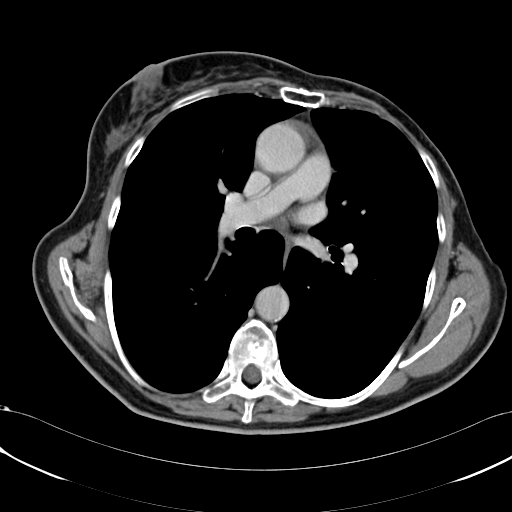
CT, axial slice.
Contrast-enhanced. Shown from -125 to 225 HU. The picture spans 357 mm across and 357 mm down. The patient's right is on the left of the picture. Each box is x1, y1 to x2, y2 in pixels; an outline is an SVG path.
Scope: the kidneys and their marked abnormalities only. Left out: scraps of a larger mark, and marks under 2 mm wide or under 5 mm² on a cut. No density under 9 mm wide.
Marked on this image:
No kidney is on this slice, which lies roughly 17 cm above the level of the kidneys.